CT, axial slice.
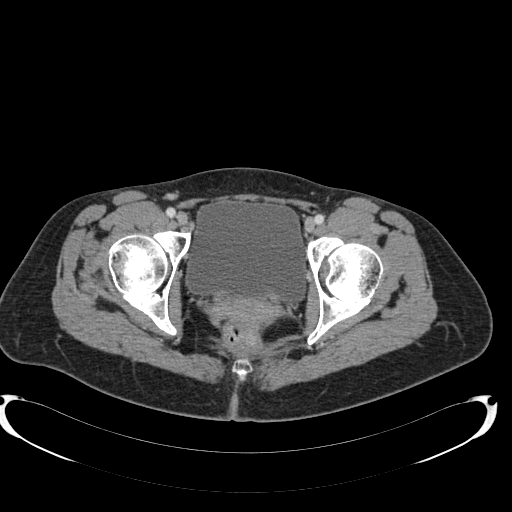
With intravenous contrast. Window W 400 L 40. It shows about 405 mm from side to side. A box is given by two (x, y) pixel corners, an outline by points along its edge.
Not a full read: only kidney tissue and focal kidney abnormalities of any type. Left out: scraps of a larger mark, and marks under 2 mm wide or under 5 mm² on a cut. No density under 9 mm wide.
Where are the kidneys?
This slice is about 17 cm below the level of the kidney and shows no kidney.
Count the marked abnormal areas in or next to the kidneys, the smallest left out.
None.